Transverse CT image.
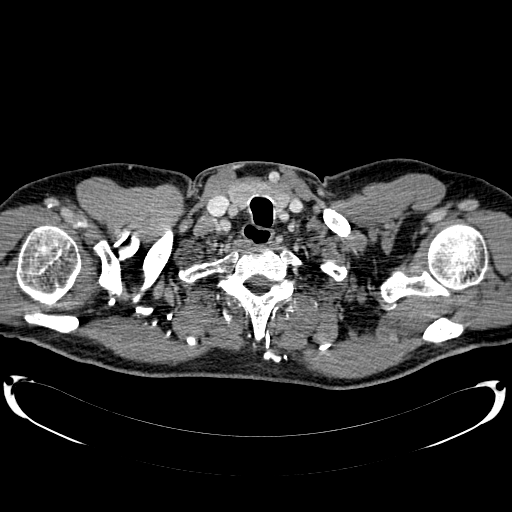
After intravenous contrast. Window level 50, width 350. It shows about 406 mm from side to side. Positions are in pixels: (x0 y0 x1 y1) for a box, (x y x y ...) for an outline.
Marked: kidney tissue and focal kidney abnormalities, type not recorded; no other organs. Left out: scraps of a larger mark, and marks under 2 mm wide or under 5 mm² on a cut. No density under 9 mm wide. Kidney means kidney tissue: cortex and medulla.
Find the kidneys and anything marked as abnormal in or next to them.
This slice is about 30 cm above the level of the kidneys and shows no kidney.